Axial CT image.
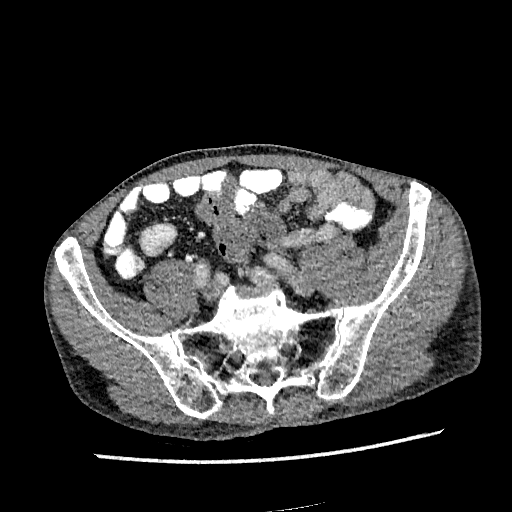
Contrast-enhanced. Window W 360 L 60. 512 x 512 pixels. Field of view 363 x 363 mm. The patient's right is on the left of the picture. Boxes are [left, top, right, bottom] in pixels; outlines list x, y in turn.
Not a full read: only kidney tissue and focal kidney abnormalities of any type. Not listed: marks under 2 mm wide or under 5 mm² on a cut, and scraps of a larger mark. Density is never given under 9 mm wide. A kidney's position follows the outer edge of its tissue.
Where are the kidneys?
No kidney is on this slice, which lies about 6 cm below the level of the kidneys.
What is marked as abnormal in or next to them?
None.